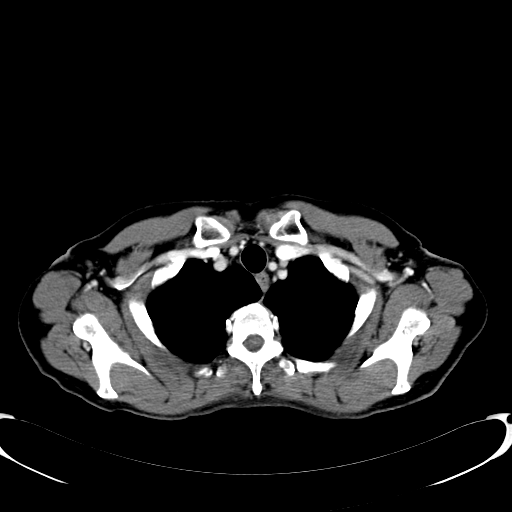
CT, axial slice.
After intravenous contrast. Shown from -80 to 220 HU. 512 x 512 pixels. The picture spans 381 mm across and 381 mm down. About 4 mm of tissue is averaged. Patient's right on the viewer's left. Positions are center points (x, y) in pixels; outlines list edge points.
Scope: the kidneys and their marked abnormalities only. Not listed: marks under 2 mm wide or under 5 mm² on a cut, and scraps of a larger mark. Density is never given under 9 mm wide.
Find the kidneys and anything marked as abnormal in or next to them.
The slice lies above the level of the kidneys, by roughly 25 cm; no kidney tissue is cut.